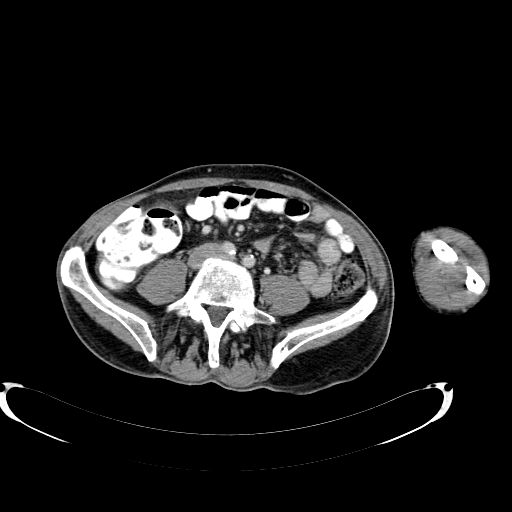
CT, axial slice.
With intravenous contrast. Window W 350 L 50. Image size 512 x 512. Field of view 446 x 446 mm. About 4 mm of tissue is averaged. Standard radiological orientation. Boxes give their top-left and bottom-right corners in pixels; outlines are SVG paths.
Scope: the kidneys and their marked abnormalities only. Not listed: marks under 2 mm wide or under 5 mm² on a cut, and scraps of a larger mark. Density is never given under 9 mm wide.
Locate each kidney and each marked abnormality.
This slice is about 3 cm below the level of the kidneys and shows no kidney.